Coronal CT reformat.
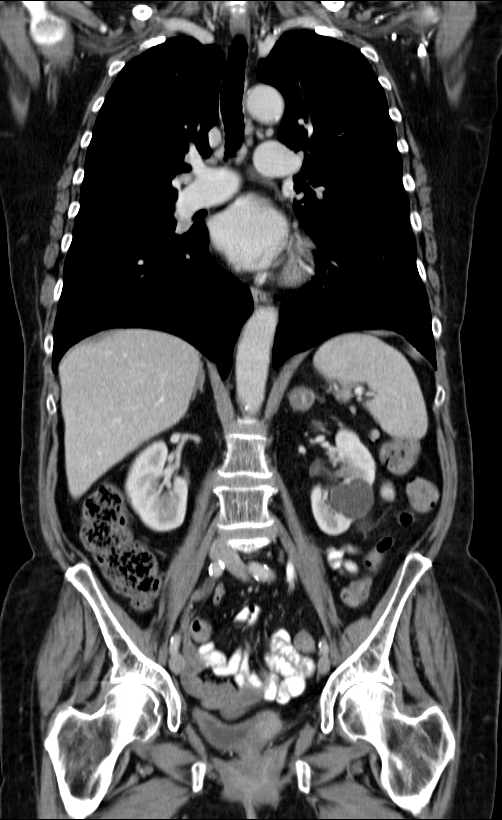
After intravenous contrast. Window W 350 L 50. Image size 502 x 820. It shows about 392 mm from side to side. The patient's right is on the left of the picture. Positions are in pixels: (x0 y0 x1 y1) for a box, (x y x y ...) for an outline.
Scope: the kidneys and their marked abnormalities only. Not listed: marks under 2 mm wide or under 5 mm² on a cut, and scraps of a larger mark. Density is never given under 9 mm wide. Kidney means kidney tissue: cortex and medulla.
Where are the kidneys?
Right kidney tissue: (124 439 190 534). Left kidney tissue: in two parts, outline (317 486 329 497 332 498 331 504 334 508 340 511 346 518 352 520 358 519 357 524 350 526 347 530 336 537 332 537 321 532 320 527 314 517 311 503 312 491) and outline (339 430 349 430 355 433 371 454 375 461 375 478 372 486 362 478 355 478 350 482 342 481 339 474 340 465 333 464 332 462 332 458 336 455 335 439).
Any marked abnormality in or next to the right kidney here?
No. No focal abnormality is marked in the right kidney on this image.
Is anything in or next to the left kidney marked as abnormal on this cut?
Yes. The left kidney has an abnormality of 41 x 33 mm, lateral lower pole, at (326 477 374 528); about 10 HU inside, near water density.